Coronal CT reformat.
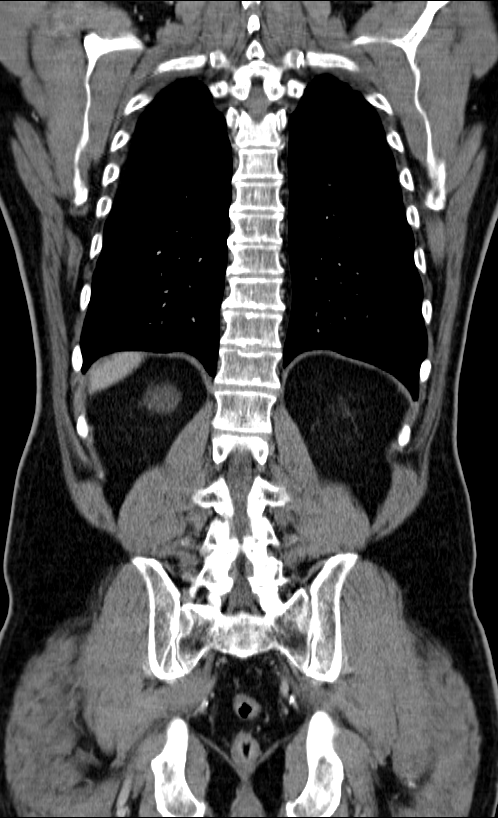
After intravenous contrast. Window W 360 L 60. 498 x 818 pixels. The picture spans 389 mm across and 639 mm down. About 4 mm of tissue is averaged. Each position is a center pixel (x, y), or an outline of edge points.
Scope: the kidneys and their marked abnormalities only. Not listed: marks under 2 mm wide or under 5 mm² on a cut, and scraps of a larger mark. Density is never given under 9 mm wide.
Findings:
No right kidney tissue is outlined on this cut, only the abnormality. No left kidney on this image.
Abnormality of the right kidney, 26 mm, at center (164, 399); attenuation near 0 HU, close to water in density.